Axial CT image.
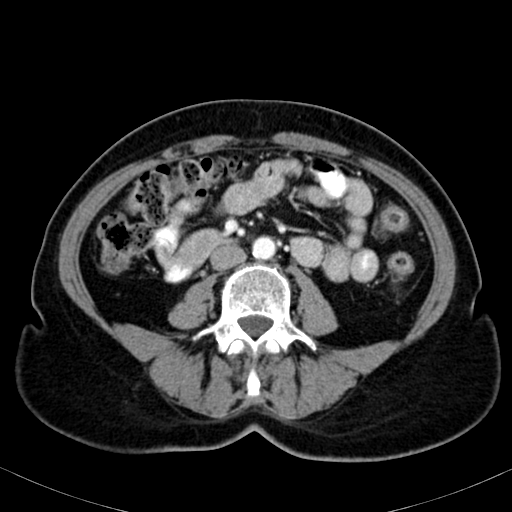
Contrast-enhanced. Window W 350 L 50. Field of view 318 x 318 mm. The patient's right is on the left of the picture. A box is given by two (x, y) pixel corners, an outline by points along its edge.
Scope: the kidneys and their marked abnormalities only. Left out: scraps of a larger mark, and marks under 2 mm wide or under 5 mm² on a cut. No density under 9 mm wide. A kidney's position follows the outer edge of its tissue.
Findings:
No kidney is on this slice, which lies less than 3 cm below the level of the kidneys.